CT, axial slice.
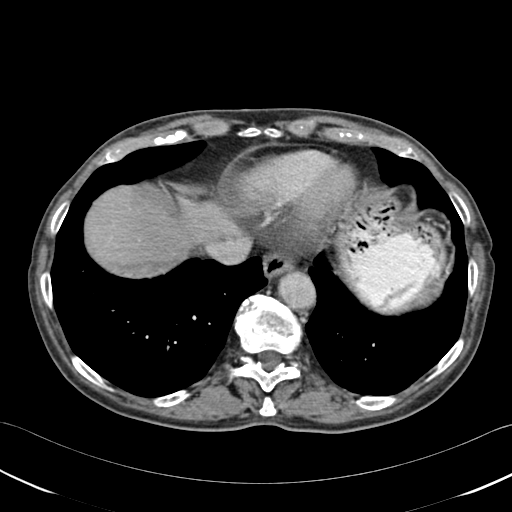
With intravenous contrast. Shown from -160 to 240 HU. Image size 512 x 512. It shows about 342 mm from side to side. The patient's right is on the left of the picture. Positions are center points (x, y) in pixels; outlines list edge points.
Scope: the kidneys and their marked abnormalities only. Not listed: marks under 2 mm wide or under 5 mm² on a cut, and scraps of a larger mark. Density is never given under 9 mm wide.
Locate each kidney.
No kidney is on this slice, which lies roughly 6 cm above the level of the kidneys.
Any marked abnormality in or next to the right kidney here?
No.
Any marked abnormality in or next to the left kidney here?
No.